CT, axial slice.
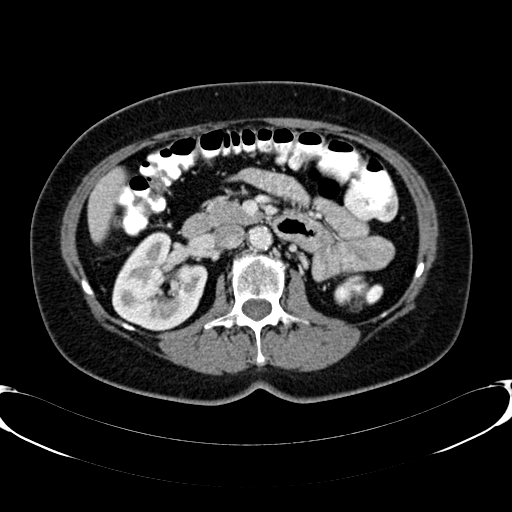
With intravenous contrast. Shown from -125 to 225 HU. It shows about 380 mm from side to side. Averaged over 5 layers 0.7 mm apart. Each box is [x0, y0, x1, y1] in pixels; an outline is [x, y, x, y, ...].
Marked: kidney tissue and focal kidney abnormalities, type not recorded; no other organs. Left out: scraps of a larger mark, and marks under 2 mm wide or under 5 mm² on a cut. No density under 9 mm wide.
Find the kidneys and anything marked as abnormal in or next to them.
The right renal parenchyma is at [110, 230, 210, 333], at the level of its mid portion. The left kidney is absent.
No focal abnormality is marked in the right kidney on this image.